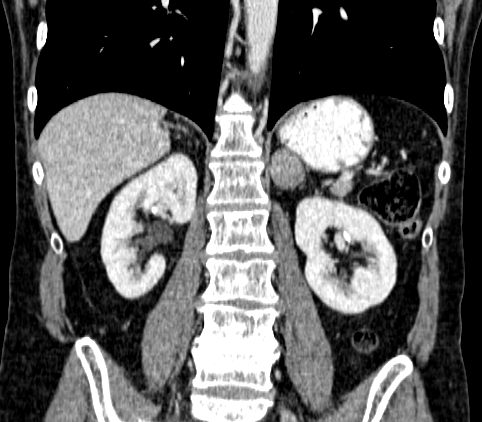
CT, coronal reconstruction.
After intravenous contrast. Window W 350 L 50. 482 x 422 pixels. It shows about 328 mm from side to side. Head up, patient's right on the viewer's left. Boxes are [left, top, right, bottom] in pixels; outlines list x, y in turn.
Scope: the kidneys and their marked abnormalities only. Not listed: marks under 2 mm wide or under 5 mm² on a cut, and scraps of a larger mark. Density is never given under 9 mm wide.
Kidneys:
The right renal parenchyma is at [99, 150, 199, 302]. The left renal parenchyma is at [293, 197, 398, 315].
No focal abnormality is marked in either kidney on this image.